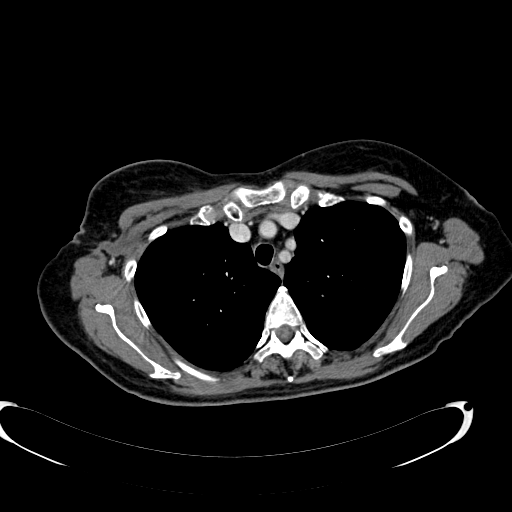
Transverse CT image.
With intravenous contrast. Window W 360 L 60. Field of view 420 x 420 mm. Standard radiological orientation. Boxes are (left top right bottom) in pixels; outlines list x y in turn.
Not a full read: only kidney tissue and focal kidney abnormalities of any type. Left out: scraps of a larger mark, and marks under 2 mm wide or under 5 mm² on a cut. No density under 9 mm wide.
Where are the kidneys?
No kidney is on this slice, which lies roughly 20 cm above the level of the kidneys.
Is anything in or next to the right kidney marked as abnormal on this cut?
No.
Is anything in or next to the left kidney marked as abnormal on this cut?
No.